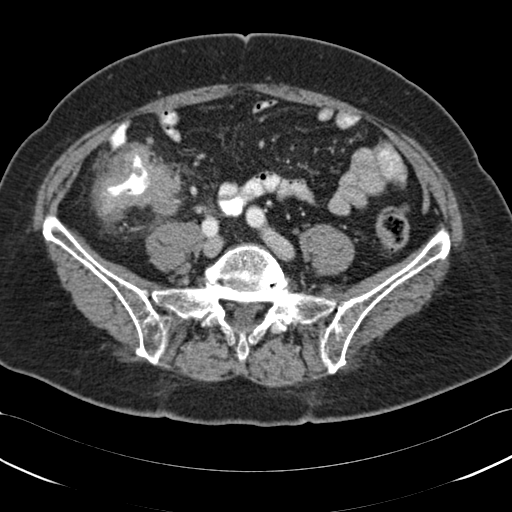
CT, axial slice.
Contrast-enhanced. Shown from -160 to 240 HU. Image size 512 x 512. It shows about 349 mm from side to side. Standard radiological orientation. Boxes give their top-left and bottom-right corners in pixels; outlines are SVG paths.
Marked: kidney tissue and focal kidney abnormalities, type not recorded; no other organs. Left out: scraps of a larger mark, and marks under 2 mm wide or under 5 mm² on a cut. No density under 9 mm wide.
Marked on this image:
This slice is about 4 cm below the level of the kidneys and shows no kidney.